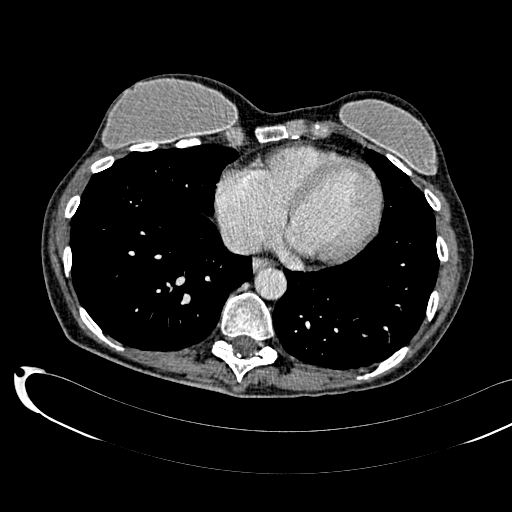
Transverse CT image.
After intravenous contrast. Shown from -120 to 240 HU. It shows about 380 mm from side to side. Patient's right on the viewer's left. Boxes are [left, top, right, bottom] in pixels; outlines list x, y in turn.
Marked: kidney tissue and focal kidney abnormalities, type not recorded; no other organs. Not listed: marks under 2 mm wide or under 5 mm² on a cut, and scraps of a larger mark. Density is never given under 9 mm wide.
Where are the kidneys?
No kidney is on this slice, which lies roughly 5 cm above the level of the kidneys.
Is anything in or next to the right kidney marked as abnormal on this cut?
No.
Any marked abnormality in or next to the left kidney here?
No.